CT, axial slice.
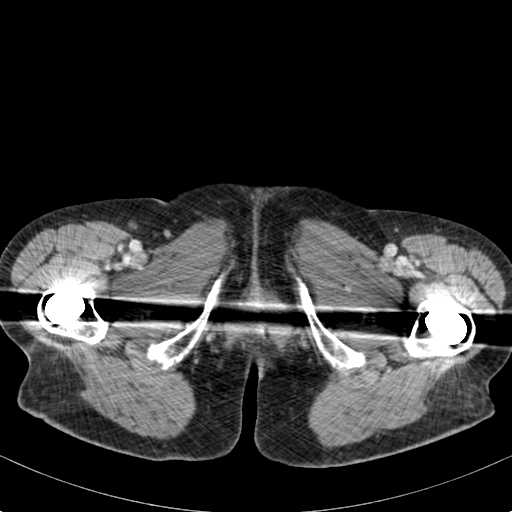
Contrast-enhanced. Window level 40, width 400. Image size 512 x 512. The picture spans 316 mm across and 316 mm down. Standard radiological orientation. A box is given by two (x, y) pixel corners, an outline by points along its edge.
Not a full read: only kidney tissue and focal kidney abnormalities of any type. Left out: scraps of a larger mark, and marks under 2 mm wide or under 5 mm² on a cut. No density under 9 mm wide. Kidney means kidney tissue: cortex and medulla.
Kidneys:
The slice lies below the level of the kidneys, by about 23 cm; no kidney tissue is cut.